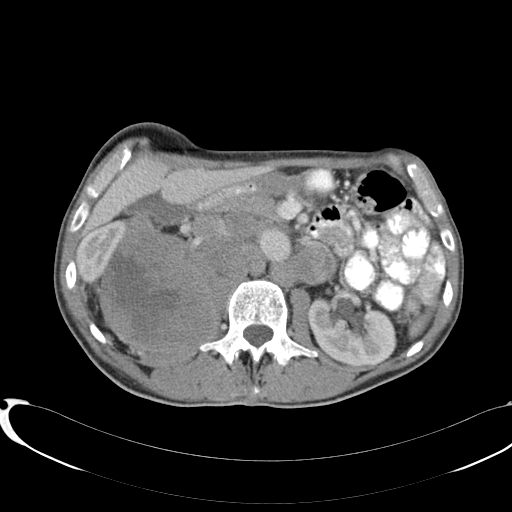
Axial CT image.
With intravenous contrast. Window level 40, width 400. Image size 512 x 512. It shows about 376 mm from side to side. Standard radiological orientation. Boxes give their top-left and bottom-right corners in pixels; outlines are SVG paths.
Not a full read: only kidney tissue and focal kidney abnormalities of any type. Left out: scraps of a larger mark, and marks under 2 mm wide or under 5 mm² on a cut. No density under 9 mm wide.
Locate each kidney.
The right renal parenchyma is at x1=74 y1=219 x2=129 y2=284. Left kidney x1=307 y1=299 x2=398 y2=369, cut through its mid portion.
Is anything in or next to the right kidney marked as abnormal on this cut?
No. No focal abnormality is marked in the right kidney on this image.
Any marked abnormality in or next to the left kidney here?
No. No focal abnormality is marked in the left kidney on this image.